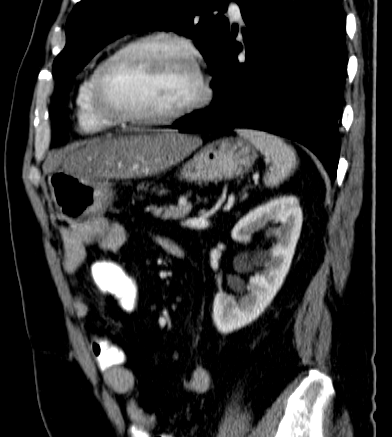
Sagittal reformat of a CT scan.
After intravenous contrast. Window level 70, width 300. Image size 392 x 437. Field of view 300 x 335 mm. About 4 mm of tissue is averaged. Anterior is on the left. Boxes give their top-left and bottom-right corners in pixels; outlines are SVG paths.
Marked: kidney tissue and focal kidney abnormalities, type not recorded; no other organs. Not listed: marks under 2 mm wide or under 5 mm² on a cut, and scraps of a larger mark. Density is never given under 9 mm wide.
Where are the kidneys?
Left kidney x1=210 y1=193 x2=305 y2=336.
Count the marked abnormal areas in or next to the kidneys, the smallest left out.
None.
The left kidney shows no marked focal abnormality here.